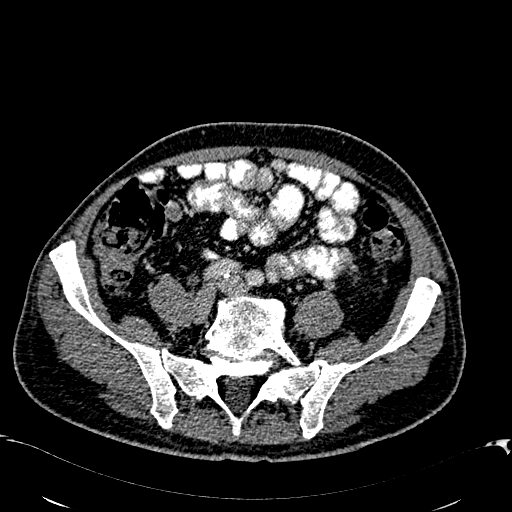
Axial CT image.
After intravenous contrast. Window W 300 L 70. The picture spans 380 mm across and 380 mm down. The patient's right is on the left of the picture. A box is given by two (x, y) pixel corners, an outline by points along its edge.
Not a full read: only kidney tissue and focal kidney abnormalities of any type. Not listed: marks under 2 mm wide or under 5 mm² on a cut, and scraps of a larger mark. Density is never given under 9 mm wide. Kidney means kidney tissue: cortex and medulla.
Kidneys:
No right kidney on this image. The left kidney is barely touched by this cut.